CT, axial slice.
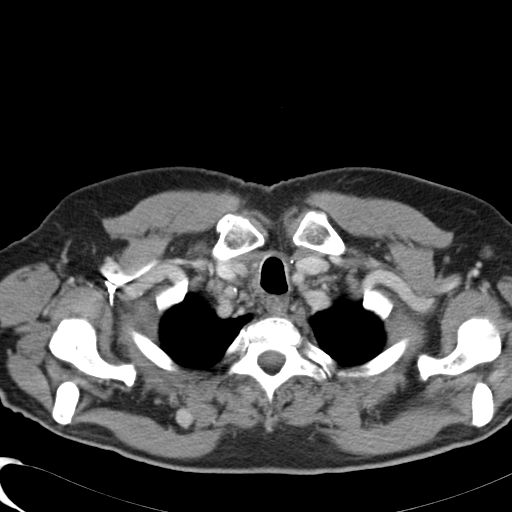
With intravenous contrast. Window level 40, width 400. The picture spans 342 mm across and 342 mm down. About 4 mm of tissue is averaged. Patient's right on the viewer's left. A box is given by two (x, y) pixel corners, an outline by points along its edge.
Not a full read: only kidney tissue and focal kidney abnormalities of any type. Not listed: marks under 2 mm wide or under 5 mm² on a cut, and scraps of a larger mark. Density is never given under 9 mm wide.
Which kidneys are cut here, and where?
The slice lies above the level of the kidneys, by about 26 cm; no kidney tissue is cut.
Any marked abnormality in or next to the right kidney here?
No.
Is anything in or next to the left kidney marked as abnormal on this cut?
No.